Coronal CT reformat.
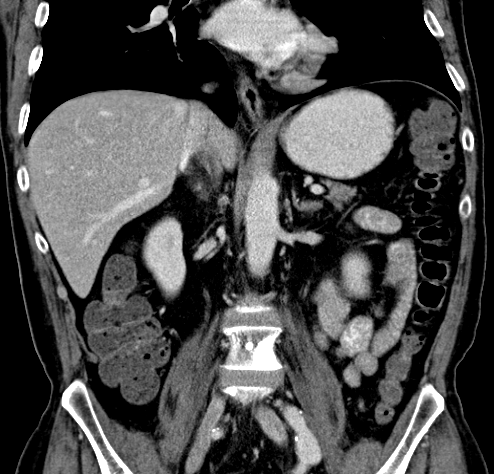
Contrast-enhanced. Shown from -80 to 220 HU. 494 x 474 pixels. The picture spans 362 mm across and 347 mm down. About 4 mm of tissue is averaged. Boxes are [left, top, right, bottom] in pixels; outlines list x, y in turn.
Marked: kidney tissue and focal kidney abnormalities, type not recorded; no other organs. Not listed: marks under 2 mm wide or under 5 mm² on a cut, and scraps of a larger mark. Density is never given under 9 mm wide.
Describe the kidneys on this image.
Right kidney tissue: [141, 217, 188, 297]. Left kidney tissue: [340, 250, 373, 298].
No focal abnormality is marked in either kidney on this image.